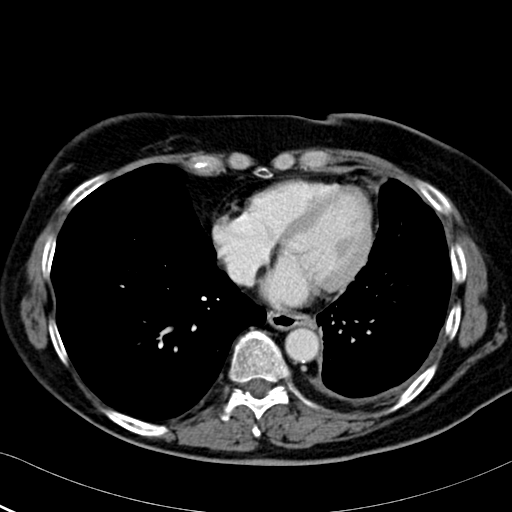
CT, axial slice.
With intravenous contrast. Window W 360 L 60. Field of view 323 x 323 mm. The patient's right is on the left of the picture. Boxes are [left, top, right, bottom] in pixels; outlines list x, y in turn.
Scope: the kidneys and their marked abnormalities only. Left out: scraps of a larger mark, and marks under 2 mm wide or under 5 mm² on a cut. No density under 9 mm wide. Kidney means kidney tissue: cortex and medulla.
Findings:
The slice lies above the level of the kidneys, by about 9 cm; no kidney tissue is cut.